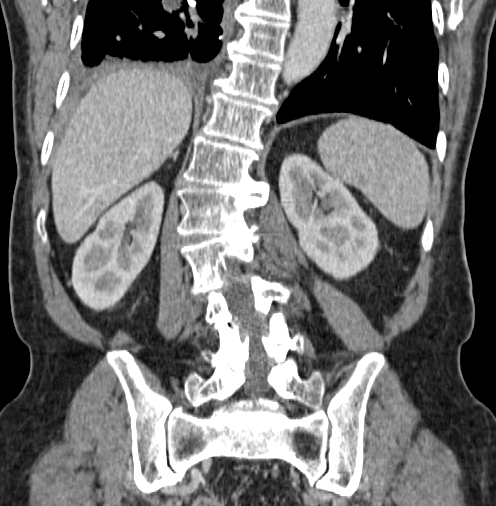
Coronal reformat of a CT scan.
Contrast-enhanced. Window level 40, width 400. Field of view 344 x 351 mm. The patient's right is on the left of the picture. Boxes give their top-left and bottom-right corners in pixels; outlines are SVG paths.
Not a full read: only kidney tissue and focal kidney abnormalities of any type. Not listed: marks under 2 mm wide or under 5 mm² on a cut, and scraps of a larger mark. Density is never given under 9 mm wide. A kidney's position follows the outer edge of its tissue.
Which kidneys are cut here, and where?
Right kidney x1=70 y1=180 x2=166 y2=311. The left renal parenchyma is at x1=277 y1=152 x2=380 y2=279.
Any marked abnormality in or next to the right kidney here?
No. The right kidney shows no marked focal abnormality here.
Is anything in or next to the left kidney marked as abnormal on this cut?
No. No focal abnormality is recorded in the left kidney on this cut.